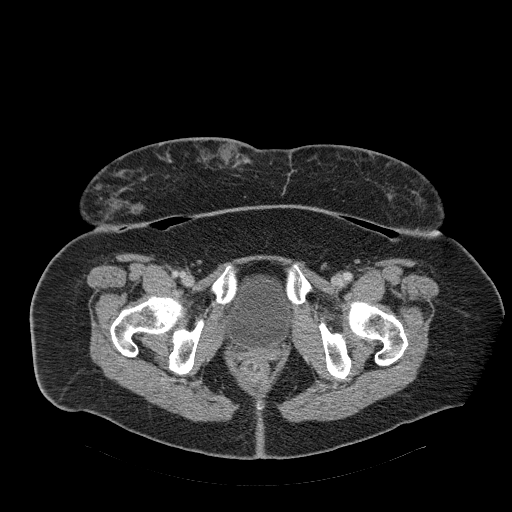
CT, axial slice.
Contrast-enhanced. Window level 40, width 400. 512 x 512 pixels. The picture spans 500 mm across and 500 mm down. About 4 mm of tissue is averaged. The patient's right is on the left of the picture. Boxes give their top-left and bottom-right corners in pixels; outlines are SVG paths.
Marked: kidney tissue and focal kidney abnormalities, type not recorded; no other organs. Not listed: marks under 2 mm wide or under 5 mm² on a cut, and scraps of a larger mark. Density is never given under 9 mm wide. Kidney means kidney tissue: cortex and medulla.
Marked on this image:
This slice is about 23 cm below the level of the kidneys and shows no kidney.